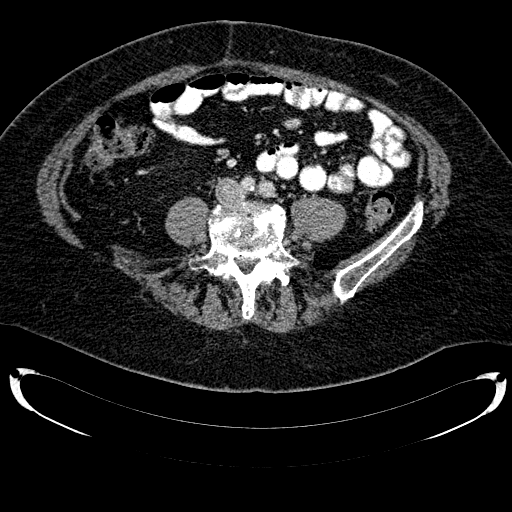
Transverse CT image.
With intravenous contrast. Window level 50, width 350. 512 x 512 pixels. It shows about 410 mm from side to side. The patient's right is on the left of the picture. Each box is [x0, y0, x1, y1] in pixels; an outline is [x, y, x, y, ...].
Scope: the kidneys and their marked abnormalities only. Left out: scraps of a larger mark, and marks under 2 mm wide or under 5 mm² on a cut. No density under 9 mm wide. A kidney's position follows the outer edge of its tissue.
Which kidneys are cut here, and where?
The slice lies below the level of the kidney, by less than 3 cm; no kidney tissue is cut.
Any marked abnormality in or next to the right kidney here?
No.
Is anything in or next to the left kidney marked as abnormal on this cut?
No.